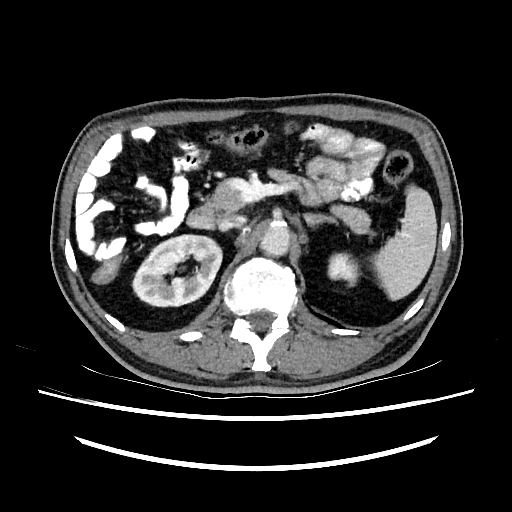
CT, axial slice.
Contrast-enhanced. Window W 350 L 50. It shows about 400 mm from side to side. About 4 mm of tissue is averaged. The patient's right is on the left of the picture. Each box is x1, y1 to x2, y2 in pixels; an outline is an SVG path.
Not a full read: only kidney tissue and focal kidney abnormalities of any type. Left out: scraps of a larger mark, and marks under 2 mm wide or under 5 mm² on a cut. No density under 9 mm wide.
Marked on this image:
The right renal parenchyma is at x1=130 y1=232 x2=225 y2=310. Left kidney x1=327 y1=253 x2=359 y2=286, cut through its upper third.
No focal lesion is recorded in either kidney on this cut.